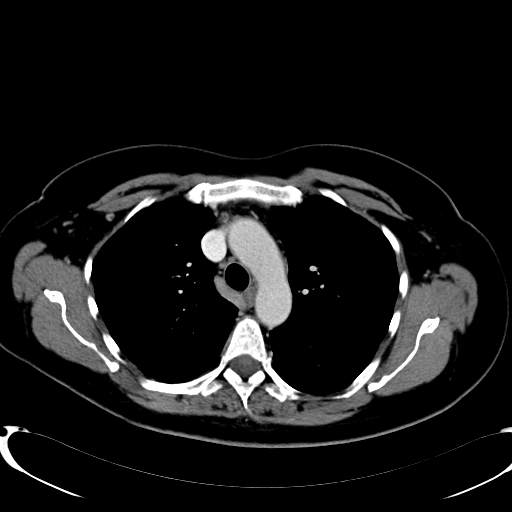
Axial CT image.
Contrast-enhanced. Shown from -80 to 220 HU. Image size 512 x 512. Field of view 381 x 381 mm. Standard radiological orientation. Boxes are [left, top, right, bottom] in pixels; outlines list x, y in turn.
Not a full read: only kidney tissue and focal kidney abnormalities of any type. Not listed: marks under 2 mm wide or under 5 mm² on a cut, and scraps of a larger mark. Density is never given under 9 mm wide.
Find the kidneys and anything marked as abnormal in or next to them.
This slice is roughly 18 cm above the level of the kidneys and shows no kidney.